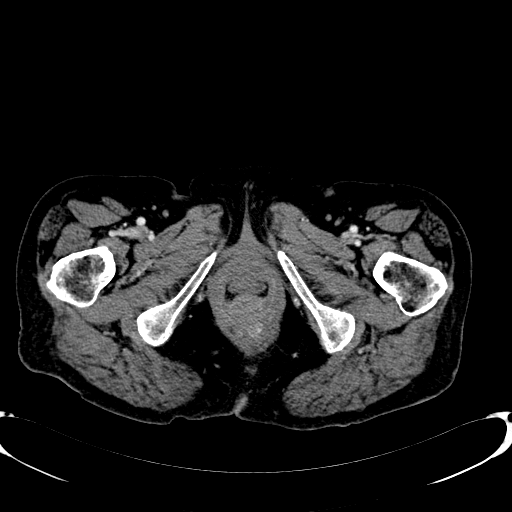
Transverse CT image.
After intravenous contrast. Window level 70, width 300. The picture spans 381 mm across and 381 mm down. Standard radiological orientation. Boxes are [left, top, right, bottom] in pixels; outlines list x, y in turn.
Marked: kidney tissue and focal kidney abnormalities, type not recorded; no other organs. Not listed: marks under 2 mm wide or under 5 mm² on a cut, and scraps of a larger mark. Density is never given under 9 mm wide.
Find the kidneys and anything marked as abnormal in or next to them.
No kidney is on this slice, which lies about 18 cm below the level of the kidney.